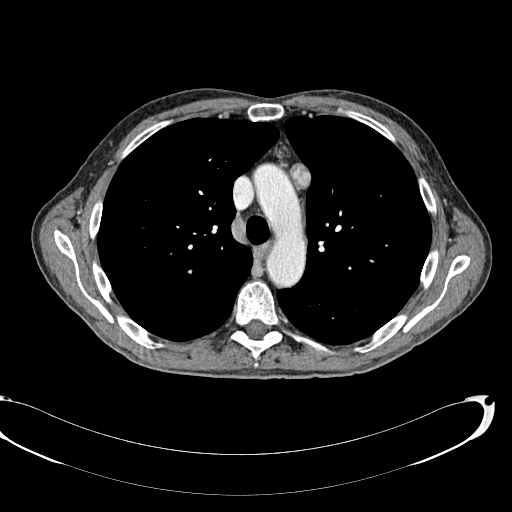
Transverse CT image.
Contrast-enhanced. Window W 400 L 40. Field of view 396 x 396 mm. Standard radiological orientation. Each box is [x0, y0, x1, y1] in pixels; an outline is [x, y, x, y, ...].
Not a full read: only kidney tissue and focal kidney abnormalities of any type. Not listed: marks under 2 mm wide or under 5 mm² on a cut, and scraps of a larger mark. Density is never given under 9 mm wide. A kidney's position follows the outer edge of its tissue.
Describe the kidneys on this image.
No kidney is on this slice, which lies roughly 17 cm above the level of the kidney.